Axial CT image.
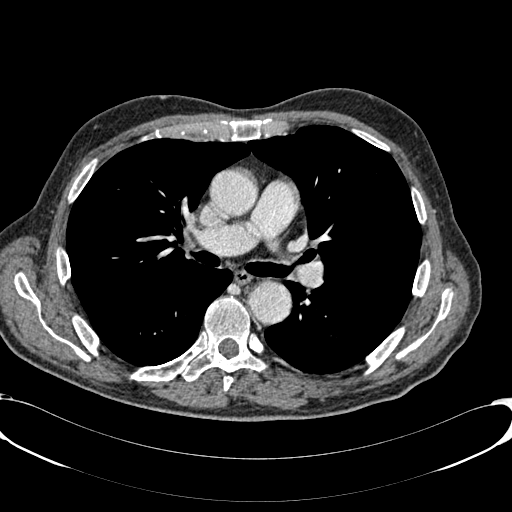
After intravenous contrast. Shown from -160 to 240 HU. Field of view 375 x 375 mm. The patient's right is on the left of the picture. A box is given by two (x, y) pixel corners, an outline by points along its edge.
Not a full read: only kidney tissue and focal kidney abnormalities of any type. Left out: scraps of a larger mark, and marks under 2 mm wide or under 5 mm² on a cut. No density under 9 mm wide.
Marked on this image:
This slice is roughly 15 cm above the level of the kidneys and shows no kidney.